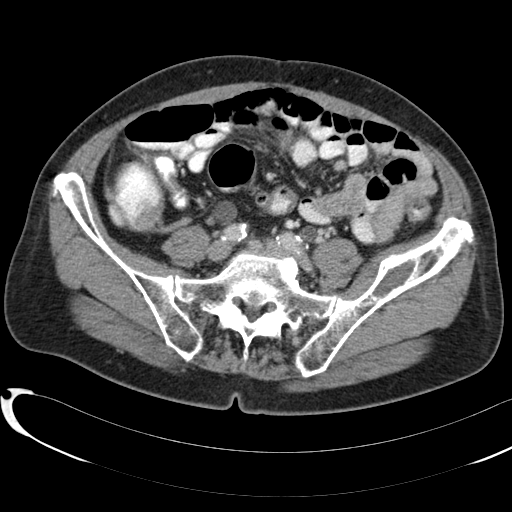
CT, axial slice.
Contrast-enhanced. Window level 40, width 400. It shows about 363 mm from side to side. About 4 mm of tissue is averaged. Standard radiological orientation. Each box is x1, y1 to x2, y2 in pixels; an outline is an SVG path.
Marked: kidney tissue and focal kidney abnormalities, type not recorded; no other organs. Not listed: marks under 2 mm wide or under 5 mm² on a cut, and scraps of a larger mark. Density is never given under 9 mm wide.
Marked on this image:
This slice is about 3 cm below the level of the kidneys and shows no kidney.